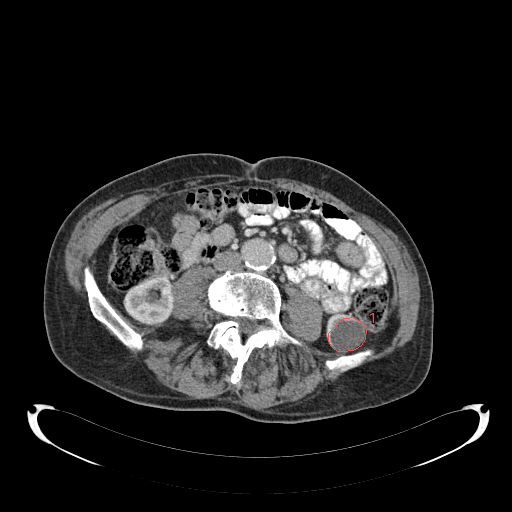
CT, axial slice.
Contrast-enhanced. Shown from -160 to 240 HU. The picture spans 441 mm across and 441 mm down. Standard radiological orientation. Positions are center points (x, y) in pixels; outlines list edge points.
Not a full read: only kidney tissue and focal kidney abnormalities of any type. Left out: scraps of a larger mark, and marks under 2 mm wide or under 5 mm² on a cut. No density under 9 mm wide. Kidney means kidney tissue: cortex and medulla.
Right kidney tissue: outline (157, 276) (167, 277) (171, 282) (173, 311) (166, 322) (149, 326) (139, 323) (137, 320) (129, 315) (128, 312) (125, 310) (124, 300) (125, 296) (128, 294) (130, 289) (137, 286) (145, 280) (150, 279) (151, 277), cut through its lower pole. Left kidney tissue: outline (337, 315) (346, 315) (351, 317) (351, 319) (350, 320) (344, 320) (339, 323) (337, 327) (330, 334) (330, 339) (327, 339) (326, 336) (327, 322) (329, 321) (330, 317), at the level of its lower pole.
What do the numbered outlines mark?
1. 32 by 26 mm focal abnormality of the left kidney, mean about 15 HU, near water density.